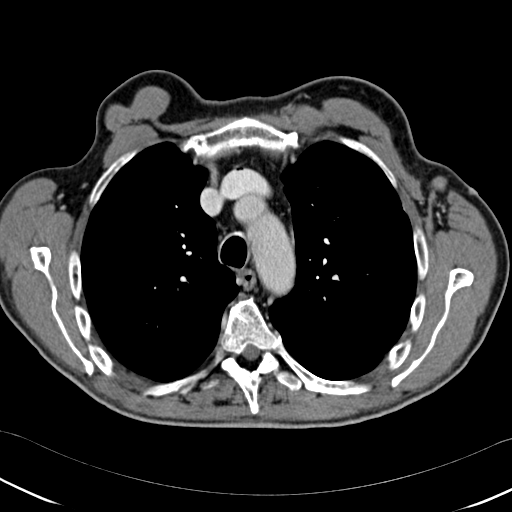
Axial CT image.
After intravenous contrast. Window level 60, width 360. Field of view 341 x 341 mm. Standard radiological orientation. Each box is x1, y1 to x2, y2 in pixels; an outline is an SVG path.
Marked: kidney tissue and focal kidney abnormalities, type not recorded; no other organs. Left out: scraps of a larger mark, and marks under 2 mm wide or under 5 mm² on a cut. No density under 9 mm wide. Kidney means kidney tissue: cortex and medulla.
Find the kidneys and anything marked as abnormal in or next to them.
No kidney is on this slice, which lies about 18 cm above the level of the kidneys.